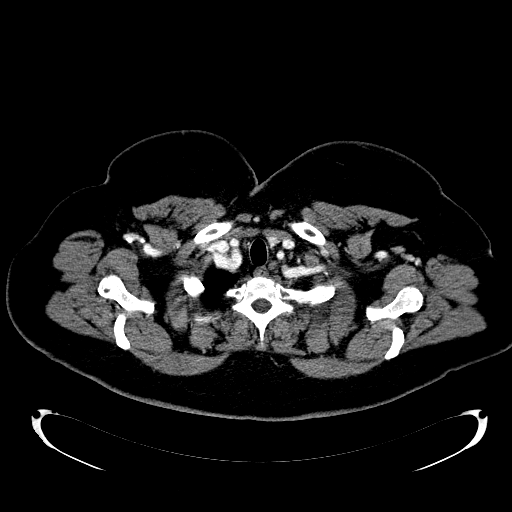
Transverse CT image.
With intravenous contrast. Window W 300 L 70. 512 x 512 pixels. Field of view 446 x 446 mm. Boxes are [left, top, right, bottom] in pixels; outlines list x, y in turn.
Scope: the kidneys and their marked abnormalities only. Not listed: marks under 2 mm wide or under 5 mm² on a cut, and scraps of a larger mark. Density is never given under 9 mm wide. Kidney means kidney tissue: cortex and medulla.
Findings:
No kidney is on this slice, which lies roughly 25 cm above the level of the kidneys.